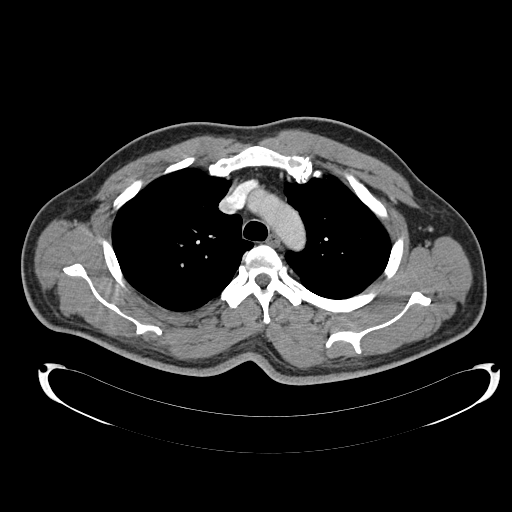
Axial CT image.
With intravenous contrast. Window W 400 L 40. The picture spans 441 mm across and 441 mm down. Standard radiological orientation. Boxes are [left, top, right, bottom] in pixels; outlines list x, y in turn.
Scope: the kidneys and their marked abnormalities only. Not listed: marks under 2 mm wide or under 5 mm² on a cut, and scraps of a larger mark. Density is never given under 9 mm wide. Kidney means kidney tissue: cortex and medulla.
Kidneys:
The slice lies above the level of the kidneys, by roughly 19 cm; no kidney tissue is cut.